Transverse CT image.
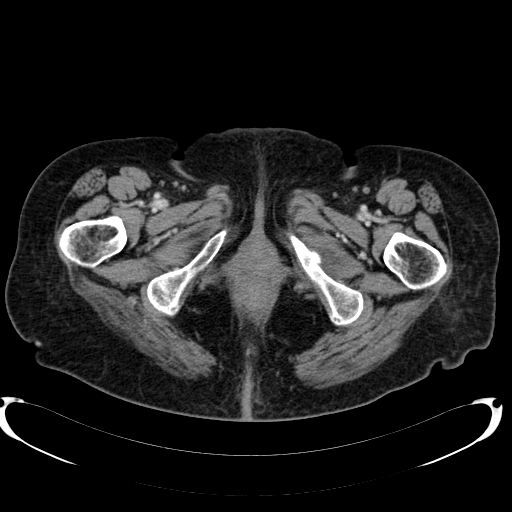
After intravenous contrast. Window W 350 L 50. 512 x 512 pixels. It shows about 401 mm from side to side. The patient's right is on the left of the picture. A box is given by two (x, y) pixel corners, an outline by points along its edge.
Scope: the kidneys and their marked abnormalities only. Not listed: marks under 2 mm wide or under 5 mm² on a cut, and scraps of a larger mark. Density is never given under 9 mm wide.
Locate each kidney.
The slice lies below the level of the kidneys, by about 18 cm; no kidney tissue is cut.
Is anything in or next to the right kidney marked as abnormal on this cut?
No.
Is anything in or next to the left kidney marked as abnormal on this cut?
No.